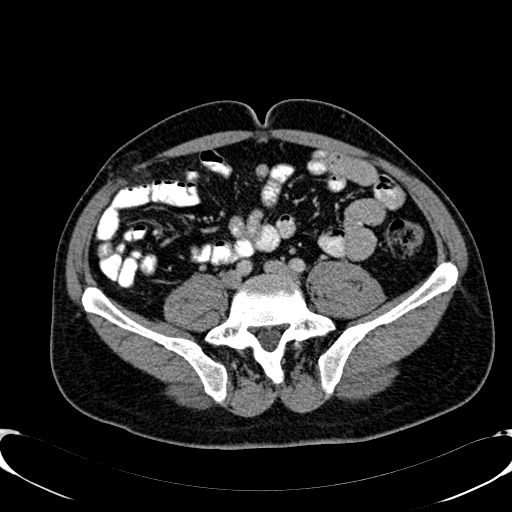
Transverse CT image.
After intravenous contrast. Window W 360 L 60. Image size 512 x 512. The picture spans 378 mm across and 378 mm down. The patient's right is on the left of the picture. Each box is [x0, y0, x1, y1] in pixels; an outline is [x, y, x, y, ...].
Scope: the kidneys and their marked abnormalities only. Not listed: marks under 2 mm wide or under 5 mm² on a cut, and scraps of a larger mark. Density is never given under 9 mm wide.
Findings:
This slice is about 3 cm below the level of the kidney and shows no kidney.